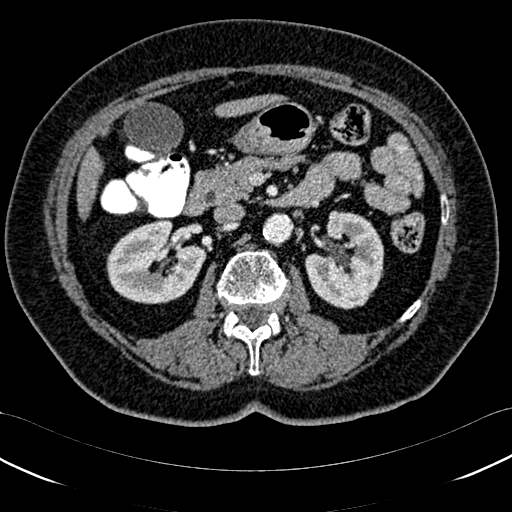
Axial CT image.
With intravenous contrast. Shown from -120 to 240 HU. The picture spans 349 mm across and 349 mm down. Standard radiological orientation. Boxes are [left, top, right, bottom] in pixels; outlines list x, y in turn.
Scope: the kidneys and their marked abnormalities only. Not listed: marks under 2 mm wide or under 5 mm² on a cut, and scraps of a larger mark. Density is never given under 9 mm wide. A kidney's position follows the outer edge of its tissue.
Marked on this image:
Right kidney tissue: outline [158, 222, 170, 223, 170, 235, 167, 239, 166, 245, 156, 257, 151, 266, 148, 268, 149, 273, 156, 274, 157, 276, 162, 277, 168, 276, 172, 272, 173, 267, 178, 263, 180, 249, 191, 245, 197, 245, 204, 249, 204, 264, 202, 265, 201, 270, 198, 272, 197, 277, 195, 278, 191, 288, 187, 290, 183, 295, 181, 295, 179, 298, 173, 299, 172, 301, 168, 301, 166, 303, 158, 304, 147, 304, 131, 301, 125, 296, 120, 295, 114, 289, 113, 284, 111, 283, 109, 274, 109, 257, 111, 251, 113, 250, 114, 246, 119, 243, 120, 239, 124, 238, 129, 233, 133, 232, 139, 227, 144, 226, 145, 224]; the slice crosses its middle third. Left kidney tissue: outline [333, 211, 339, 211, 340, 213, 356, 214, 357, 216, 368, 220, 376, 230, 378, 237, 380, 238, 381, 243, 383, 244, 383, 271, 381, 272, 380, 282, 378, 283, 377, 288, 374, 290, 374, 292, 371, 294, 368, 301, 362, 307, 352, 308, 351, 310, 345, 310, 344, 308, 336, 307, 335, 305, 332, 305, 329, 302, 324, 301, 320, 296, 318, 296, 318, 294, 312, 288, 310, 278, 308, 277, 307, 268, 305, 267, 305, 260, 307, 259, 308, 255, 318, 254, 322, 257, 330, 259, 328, 261, 330, 263, 342, 267, 346, 273, 351, 272, 350, 262, 354, 259, 353, 258, 355, 253, 355, 246, 347, 236, 343, 236, 342, 238, 336, 239, 332, 238, 327, 232, 329, 217].
No focal abnormality is marked in either kidney on this image.